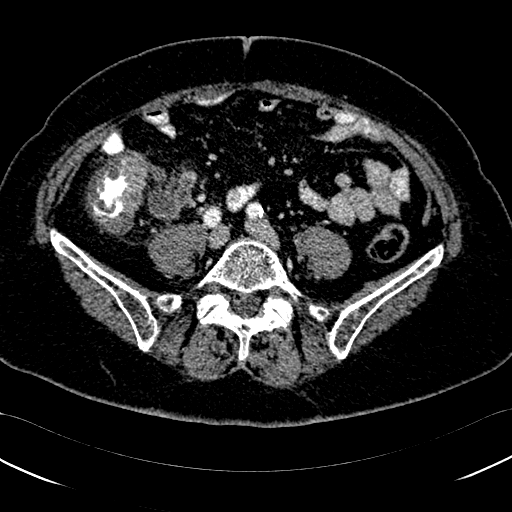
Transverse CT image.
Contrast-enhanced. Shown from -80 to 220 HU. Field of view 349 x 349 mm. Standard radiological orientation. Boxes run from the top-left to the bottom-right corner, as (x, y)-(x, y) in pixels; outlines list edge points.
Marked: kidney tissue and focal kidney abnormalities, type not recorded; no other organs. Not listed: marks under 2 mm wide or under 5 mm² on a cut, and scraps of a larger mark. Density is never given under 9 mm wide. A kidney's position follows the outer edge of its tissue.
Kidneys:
No kidney is on this slice, which lies about 3 cm below the level of the kidneys.